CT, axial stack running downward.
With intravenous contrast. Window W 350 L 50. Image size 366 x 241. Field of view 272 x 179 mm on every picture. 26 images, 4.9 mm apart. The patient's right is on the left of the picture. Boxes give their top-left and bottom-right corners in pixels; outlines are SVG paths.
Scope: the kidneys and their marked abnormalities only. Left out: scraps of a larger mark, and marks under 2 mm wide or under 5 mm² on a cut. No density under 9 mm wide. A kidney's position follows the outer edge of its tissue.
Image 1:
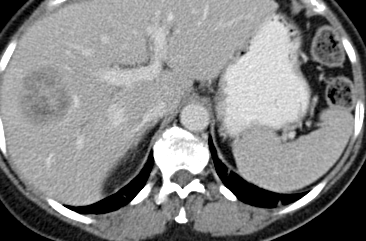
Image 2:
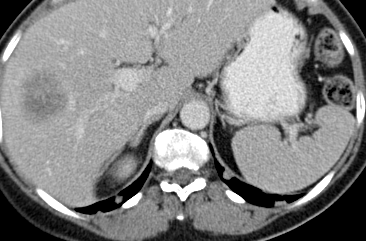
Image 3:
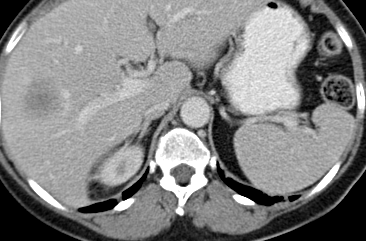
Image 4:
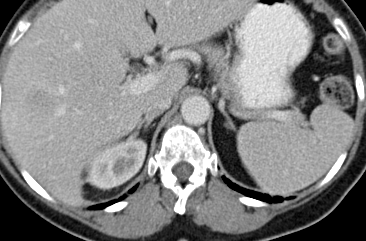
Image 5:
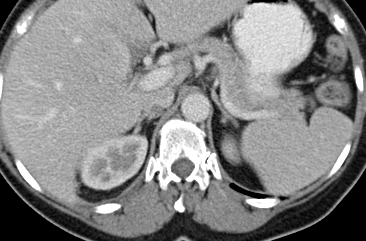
The right kidney comes into view on image 2. Left kidney: first seen on image 5. Image 5: right kidney x1=79 y1=133 x2=150 y2=192 and left kidney x1=221 y1=135 x2=241 y2=164. No abnormality is marked on images 1 to 5.
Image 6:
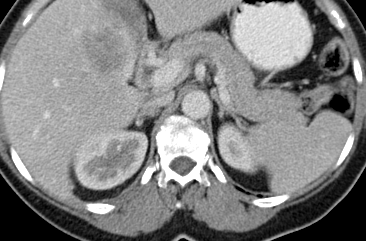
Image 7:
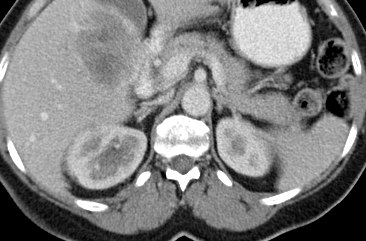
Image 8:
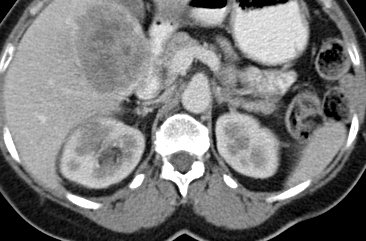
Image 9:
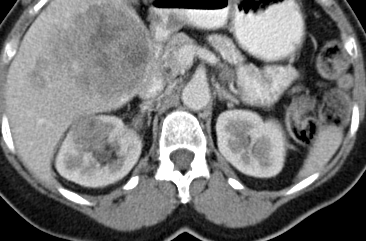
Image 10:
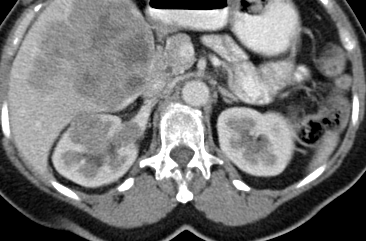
On image 8, right kidney outline M104 119L116 120L123 125L130 128H134L140 132L144 139L143 153L135 169L123 181L115 183L105 188H90L78 184L66 177L61 169V160L70 137L79 128H82L81 135L83 141L91 144L96 148L99 147L106 139L107 132L109 130L105 127H102L96 120Z and left kidney x1=214 y1=111 x2=282 y2=180. 0.9 x 0.6 cm abnormality of the right kidney, posterolateral part, at the junction of the middle third and upper third, seen on image 7, x1=70 y1=174 x2=78 y2=182. Another abnormality on the right continues beyond image 10.
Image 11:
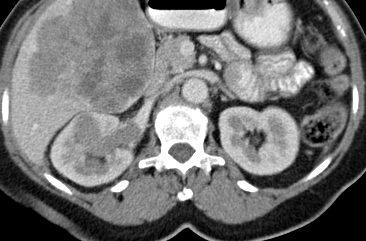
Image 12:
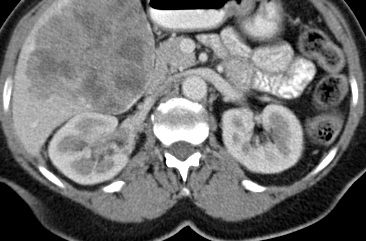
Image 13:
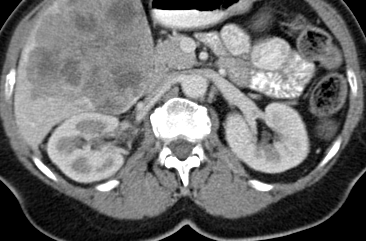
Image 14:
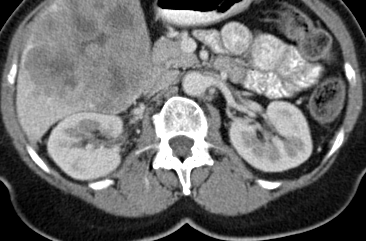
Image 12: right kidney x1=46 y1=111 x2=134 y2=187 and left kidney x1=220 y1=102 x2=304 y2=176. Abnormality of the right kidney, anterior middle third, 3.1 x 2.6 cm, seen from image 7 to 12; on image 10 it is at outline M79 114L95 115L103 123L109 126L107 144L103 148L86 149L76 145L72 141L71 139L72 122L74 117Z; attenuation near 65 HU.
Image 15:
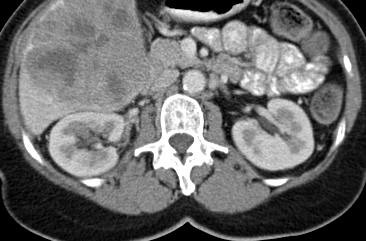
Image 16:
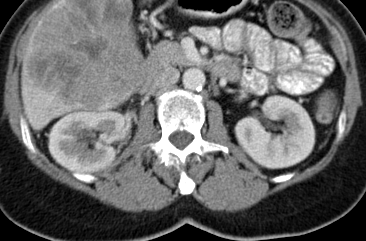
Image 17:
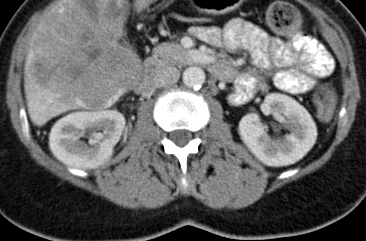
Image 17: right kidney x1=47 y1=108 x2=128 y2=173 and left kidney x1=237 y1=91 x2=319 y2=169. No abnormality is marked on images 15 to 17.
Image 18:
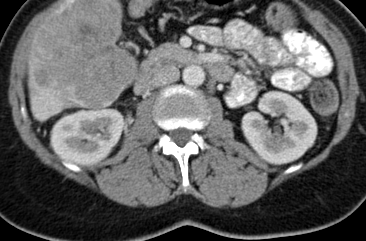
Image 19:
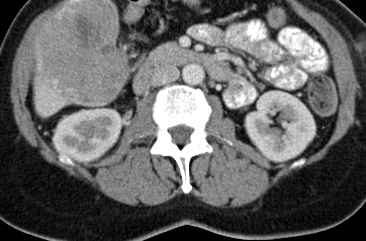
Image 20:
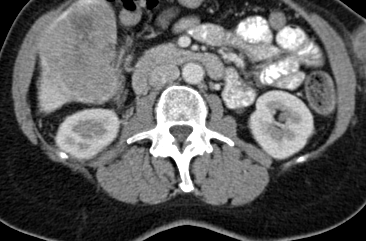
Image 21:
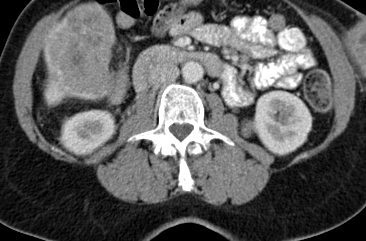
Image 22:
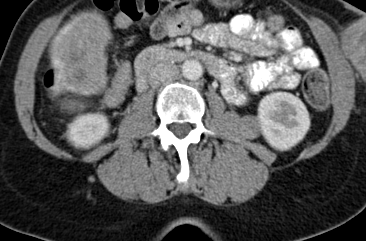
On image 18, right kidney x1=50 y1=107 x2=127 y2=168 and left kidney x1=240 y1=88 x2=319 y2=166. No abnormality is marked on images 18 to 22.
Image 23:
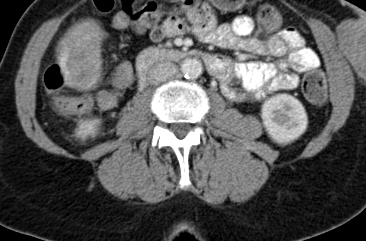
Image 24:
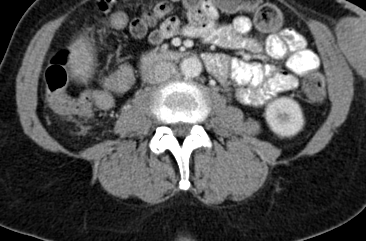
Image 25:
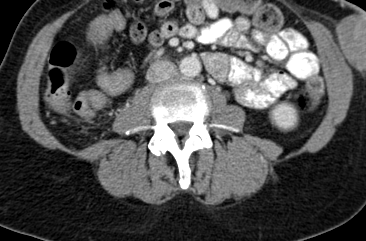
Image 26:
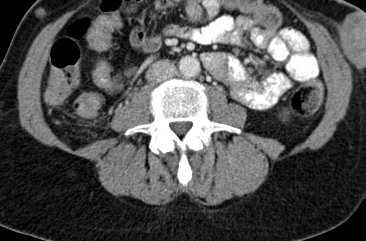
On image 23, right kidney x1=73 y1=115 x2=104 y2=143 and left kidney x1=259 y1=91 x2=310 y2=147. No abnormality is marked on images 23 to 26. Right kidney: last seen on image 23. The left kidney ends on image 25.
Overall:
Right kidney: about 12 cm long, about 170 mL of kidney tissue, two marked abnormalities.
Left kidney: about 12 cm long, about 160 mL of kidney tissue, no marked abnormalities.